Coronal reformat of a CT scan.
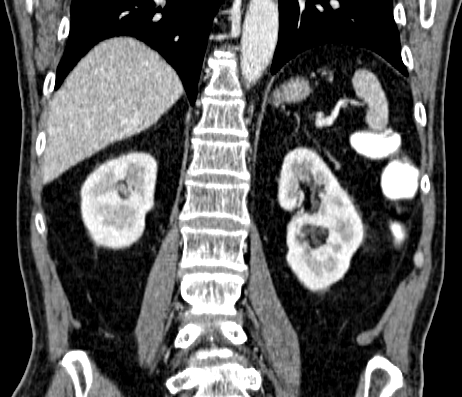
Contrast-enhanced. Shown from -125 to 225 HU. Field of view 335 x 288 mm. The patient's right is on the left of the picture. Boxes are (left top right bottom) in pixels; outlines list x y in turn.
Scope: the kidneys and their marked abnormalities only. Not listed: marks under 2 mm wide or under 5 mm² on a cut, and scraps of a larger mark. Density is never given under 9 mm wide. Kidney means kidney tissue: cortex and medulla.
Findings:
Right kidney (80 149 159 250). The left renal parenchyma is at (276 145 366 292).
No focal abnormality is marked in either kidney on this image.